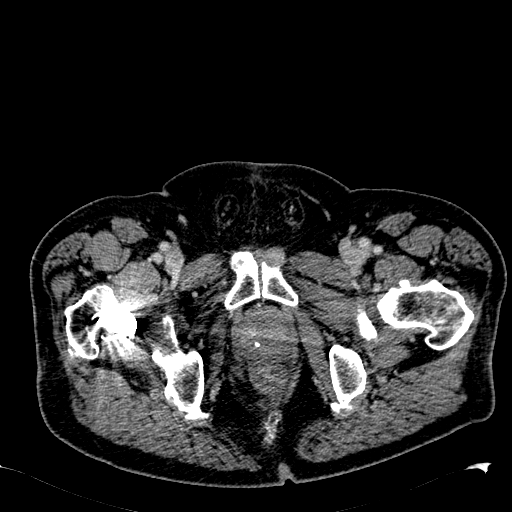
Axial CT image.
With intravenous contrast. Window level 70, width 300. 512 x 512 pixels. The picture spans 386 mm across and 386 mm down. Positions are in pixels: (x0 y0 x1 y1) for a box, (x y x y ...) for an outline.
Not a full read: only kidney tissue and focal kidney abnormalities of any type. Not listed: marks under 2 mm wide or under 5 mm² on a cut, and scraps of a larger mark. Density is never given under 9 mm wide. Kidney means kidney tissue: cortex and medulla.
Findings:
The slice lies below the level of the kidney, by roughly 17 cm; no kidney tissue is cut.